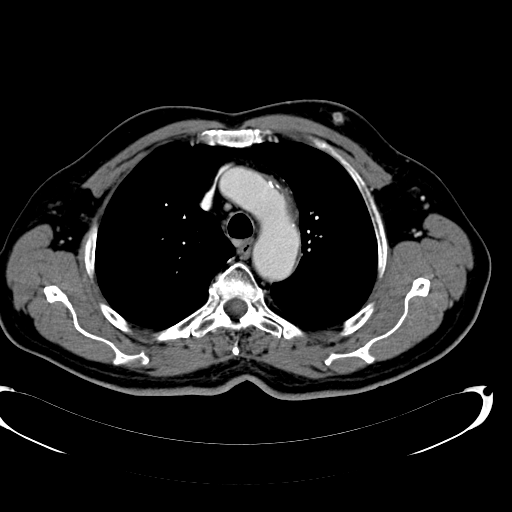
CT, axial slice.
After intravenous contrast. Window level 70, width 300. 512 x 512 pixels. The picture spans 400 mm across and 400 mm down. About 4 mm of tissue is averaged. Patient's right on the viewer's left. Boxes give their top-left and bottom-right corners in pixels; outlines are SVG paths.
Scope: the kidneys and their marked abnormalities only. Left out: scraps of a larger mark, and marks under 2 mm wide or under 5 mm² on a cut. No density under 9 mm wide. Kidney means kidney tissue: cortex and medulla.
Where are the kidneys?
The slice lies above the level of the kidney, by roughly 22 cm; no kidney tissue is cut.
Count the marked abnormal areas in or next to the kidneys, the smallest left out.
None.